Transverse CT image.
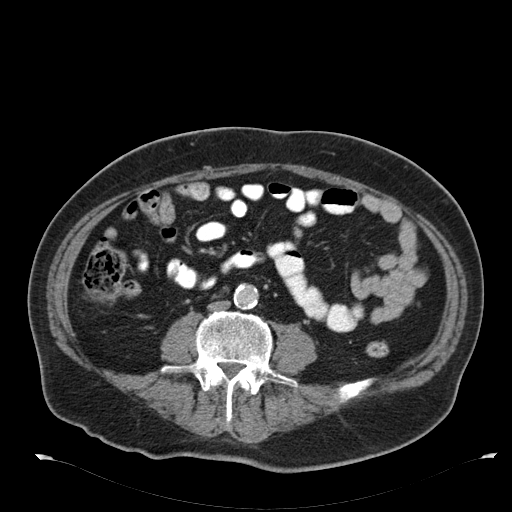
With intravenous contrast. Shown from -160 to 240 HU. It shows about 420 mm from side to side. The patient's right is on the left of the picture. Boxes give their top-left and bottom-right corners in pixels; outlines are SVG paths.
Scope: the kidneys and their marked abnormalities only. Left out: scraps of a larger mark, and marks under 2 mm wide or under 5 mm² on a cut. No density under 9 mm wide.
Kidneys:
The slice lies below the level of the kidneys, by about 3 cm; no kidney tissue is cut.